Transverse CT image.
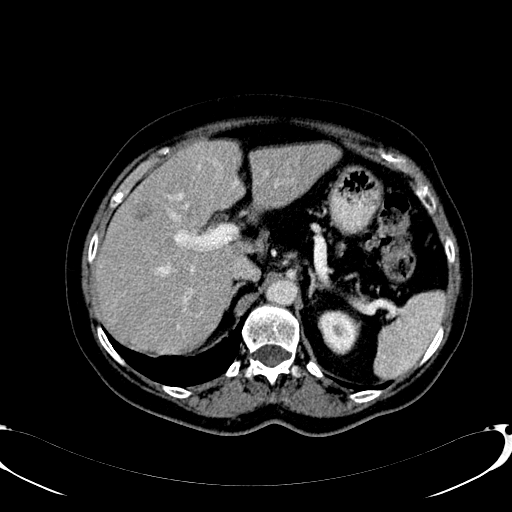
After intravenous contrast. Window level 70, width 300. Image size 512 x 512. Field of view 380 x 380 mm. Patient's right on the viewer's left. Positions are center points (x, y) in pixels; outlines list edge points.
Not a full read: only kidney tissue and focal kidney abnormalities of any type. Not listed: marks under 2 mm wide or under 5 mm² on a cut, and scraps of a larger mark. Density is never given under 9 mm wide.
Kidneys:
The right kidney is not seen on this cut. Left kidney tissue: outline (327, 311) (340, 311) (341, 313) (349, 315) (356, 323) (356, 342) (354, 343) (353, 348) (346, 353) (335, 352) (330, 348) (330, 346) (325, 341) (325, 338) (323, 337) (321, 327) (319, 326) (319, 318) (323, 313) (326, 313), cut through its upper third.
No focal lesion is recorded in the left kidney on this cut.